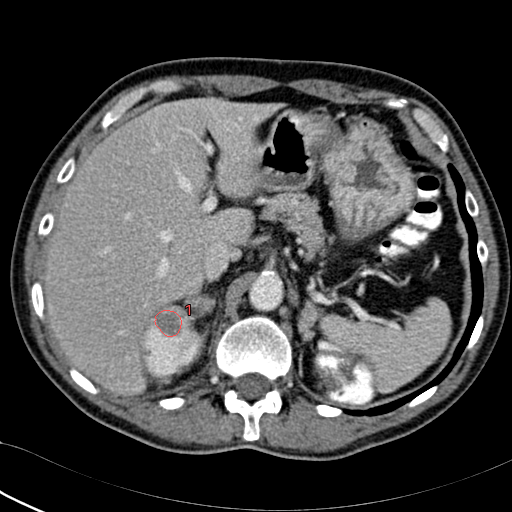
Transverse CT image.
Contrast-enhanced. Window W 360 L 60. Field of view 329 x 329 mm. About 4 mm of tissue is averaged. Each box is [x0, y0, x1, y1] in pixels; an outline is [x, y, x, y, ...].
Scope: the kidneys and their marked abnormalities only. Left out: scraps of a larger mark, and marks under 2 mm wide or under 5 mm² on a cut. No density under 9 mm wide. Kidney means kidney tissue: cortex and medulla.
Right kidney tissue: outline [165, 305, 177, 305, 185, 308, 189, 312, 194, 334, 200, 337, 201, 344, 198, 355, 190, 362, 190, 364, 181, 373, 157, 377, 150, 371, 150, 368, 145, 361, 145, 336, 147, 329, 156, 319, 157, 324, 166, 334, 172, 335, 177, 332, 180, 324, 179, 318, 175, 314, 170, 313, 169, 310, 172, 308]; the slice crosses its upper pole. The left kidney is not seen on this cut.
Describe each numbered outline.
1. Lesion of the right kidney, anterior part, 16 x 14 mm, about 50 HU inside, lower than the kidney tissue beside it (about 125 HU).